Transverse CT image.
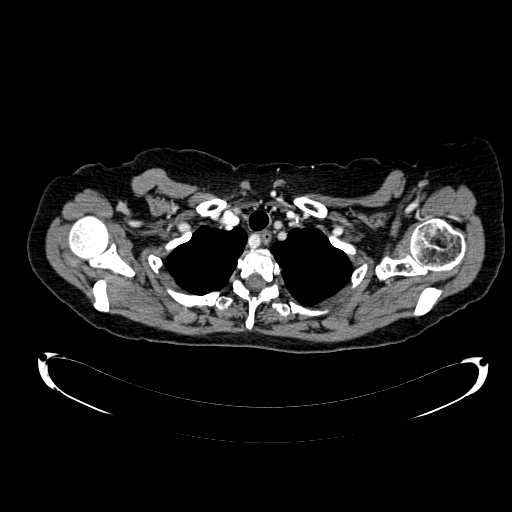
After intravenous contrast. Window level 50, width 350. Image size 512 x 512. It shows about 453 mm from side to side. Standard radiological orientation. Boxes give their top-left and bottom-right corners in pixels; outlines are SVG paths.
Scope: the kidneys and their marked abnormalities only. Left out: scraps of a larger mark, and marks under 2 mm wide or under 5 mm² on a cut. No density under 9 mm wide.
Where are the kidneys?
This slice is about 25 cm above the level of the kidneys and shows no kidney.
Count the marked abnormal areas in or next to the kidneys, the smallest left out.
None.